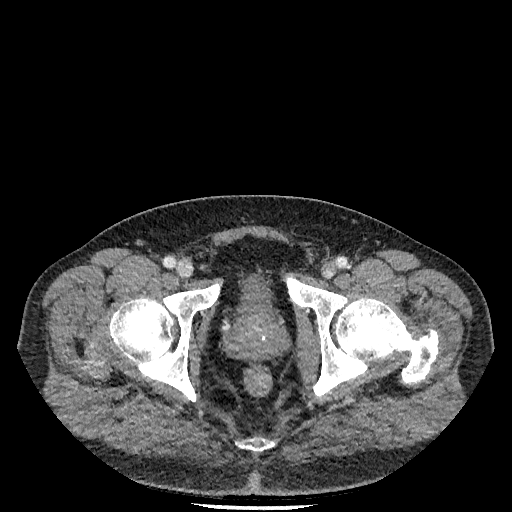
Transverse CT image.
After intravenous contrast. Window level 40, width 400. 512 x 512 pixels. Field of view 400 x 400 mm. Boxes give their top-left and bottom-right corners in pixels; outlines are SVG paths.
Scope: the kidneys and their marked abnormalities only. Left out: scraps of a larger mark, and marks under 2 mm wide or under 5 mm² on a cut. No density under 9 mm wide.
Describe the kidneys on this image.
This slice is about 16 cm below the level of the kidney and shows no kidney.